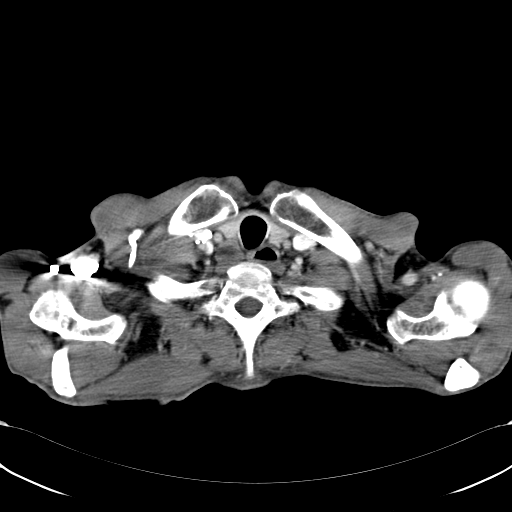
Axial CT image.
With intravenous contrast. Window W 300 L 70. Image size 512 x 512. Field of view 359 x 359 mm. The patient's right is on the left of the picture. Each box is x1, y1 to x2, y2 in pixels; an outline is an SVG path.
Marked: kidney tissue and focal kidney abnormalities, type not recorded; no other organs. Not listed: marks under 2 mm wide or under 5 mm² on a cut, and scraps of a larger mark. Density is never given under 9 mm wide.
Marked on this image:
The slice lies above the level of the kidney, by about 30 cm; no kidney tissue is cut.